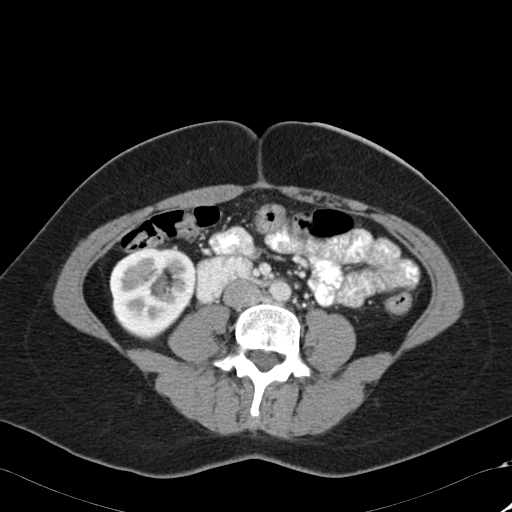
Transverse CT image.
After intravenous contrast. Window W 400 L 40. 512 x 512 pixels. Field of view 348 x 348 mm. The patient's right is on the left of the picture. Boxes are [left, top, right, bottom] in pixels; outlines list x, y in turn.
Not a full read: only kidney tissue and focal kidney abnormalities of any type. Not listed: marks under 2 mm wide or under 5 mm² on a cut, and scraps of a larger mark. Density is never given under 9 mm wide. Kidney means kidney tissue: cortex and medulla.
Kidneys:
Right kidney tissue: outline [146, 249, 171, 249, 181, 252, 192, 261, 196, 275, 194, 280, 194, 293, 189, 304, 177, 319, 159, 335, 152, 338, 145, 338, 133, 333, 119, 323, 115, 315, 113, 304, 114, 298, 110, 288, 111, 273, 113, 273, 115, 267, 128, 255]. The left kidney is not seen on this cut.
No lesion is recorded in the right kidney on this cut.